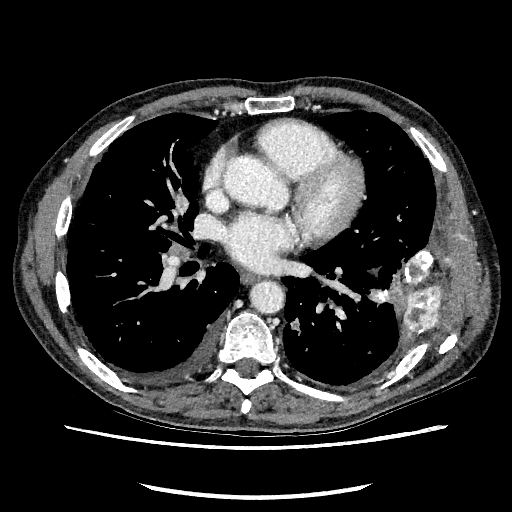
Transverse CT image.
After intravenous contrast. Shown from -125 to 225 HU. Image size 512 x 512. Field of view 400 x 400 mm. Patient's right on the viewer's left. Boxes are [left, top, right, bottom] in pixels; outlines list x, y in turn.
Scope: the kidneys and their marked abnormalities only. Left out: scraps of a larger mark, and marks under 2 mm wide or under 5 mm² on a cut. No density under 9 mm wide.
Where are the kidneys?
No kidney is on this slice, which lies roughly 10 cm above the level of the kidneys.
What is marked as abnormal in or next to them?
None.